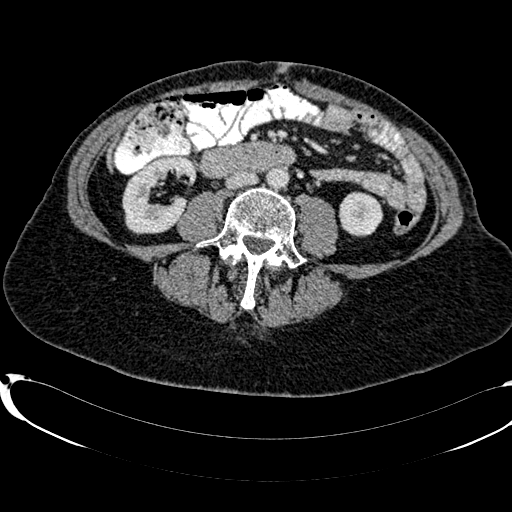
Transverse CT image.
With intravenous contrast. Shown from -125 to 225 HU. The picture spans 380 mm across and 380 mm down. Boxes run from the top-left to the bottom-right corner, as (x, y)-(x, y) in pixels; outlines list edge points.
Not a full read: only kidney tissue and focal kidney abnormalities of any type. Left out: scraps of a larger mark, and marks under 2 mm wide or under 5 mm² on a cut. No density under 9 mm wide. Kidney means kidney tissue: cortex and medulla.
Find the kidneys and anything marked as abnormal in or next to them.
Right kidney (121, 155)-(198, 235). Left kidney tissue: (338, 191)-(385, 239), at the level of its lower pole.
No focal abnormality is marked in either kidney on this image.